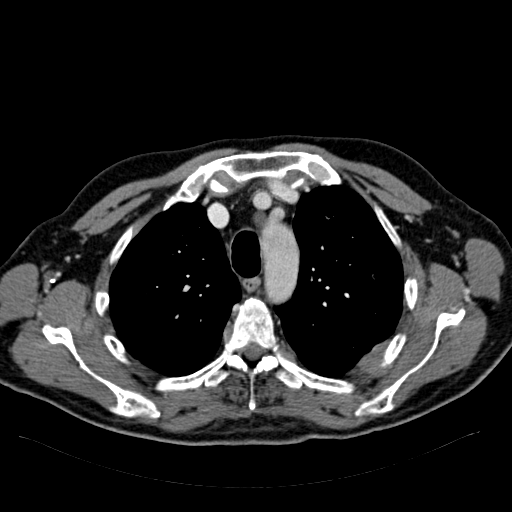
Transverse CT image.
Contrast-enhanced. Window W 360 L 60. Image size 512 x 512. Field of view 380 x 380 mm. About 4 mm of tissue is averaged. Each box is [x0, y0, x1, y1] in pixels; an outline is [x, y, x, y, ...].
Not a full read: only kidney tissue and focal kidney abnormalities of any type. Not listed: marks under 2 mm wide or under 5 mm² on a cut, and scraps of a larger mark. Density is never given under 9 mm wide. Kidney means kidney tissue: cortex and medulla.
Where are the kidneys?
No kidney is on this slice, which lies about 21 cm above the level of the kidneys.
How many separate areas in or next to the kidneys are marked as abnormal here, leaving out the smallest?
None.